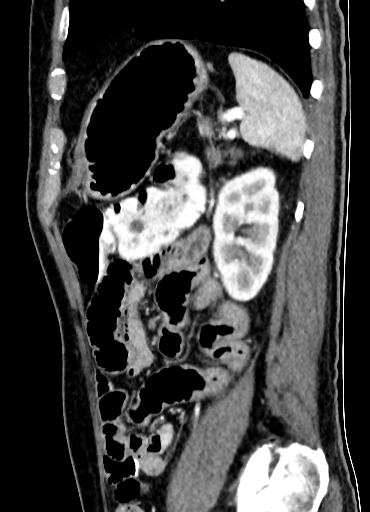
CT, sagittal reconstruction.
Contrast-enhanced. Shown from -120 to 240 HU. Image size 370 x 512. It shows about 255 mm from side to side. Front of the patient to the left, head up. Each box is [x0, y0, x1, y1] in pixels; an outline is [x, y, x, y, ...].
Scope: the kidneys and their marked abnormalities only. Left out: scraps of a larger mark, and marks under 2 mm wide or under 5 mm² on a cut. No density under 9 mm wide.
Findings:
Left kidney tissue: [211, 167, 281, 303].
The left kidney shows no marked focal abnormality here.